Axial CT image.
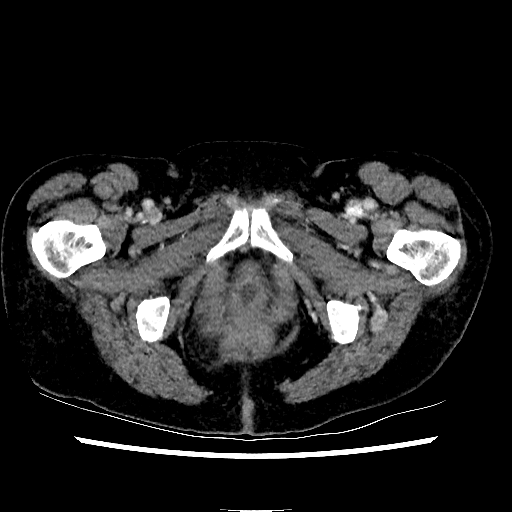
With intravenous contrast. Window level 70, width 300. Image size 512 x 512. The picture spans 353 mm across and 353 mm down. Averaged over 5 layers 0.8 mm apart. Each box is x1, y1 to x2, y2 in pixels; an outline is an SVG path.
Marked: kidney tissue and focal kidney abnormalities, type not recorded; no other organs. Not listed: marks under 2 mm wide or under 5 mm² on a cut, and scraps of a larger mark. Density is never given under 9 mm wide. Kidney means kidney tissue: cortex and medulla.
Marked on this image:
The slice lies below the level of the kidneys, by roughly 19 cm; no kidney tissue is cut.